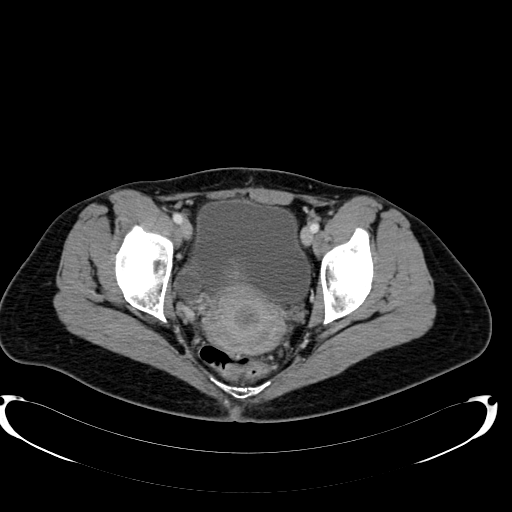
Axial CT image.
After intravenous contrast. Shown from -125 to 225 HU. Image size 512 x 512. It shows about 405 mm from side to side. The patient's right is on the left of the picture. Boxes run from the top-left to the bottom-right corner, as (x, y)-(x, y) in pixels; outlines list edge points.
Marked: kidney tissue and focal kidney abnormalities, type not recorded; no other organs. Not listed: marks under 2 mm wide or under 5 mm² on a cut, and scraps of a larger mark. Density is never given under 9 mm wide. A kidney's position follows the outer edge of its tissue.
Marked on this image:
No kidney is on this slice, which lies roughly 15 cm below the level of the kidney.